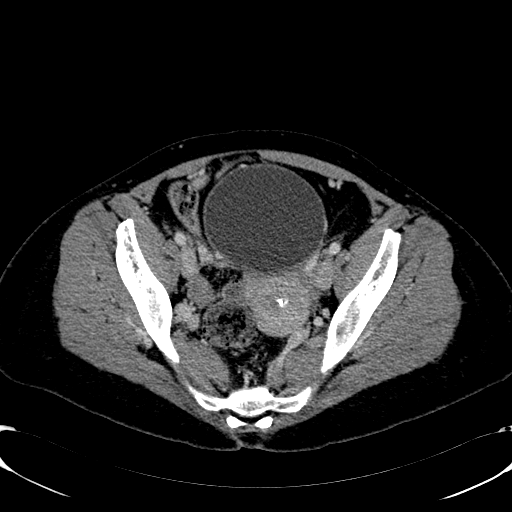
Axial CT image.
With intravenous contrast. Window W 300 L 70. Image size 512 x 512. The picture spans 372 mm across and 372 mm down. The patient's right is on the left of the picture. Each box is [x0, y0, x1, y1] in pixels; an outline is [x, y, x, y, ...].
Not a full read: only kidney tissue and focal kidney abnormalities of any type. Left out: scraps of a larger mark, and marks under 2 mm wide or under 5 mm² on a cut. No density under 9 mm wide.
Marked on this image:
The slice lies below the level of the kidneys, by about 10 cm; no kidney tissue is cut.